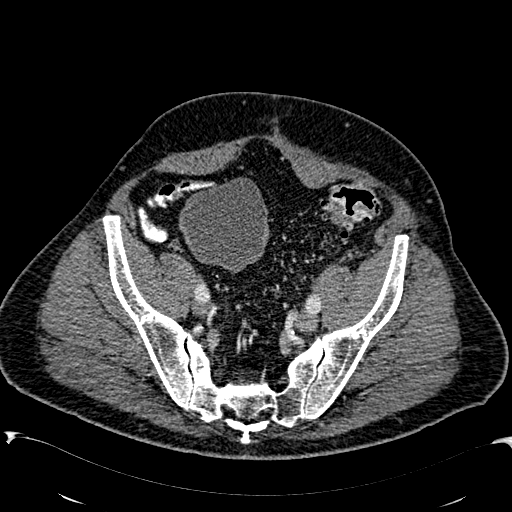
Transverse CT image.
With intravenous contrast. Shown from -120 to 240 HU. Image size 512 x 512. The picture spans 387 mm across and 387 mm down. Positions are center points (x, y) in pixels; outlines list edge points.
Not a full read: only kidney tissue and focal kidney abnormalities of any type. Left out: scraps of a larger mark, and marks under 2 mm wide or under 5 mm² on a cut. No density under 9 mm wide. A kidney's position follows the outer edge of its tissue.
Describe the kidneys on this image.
No kidney is on this slice, which lies about 11 cm below the level of the kidneys.